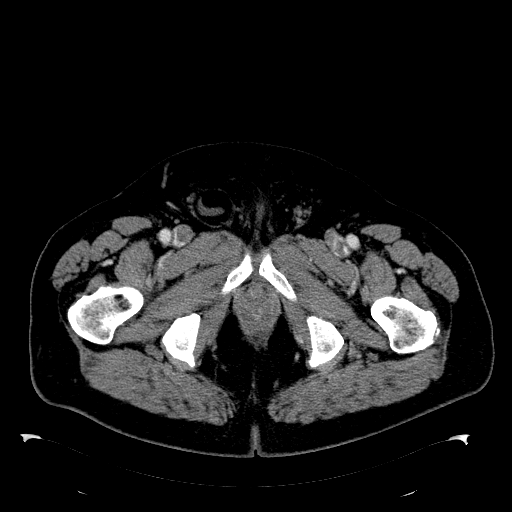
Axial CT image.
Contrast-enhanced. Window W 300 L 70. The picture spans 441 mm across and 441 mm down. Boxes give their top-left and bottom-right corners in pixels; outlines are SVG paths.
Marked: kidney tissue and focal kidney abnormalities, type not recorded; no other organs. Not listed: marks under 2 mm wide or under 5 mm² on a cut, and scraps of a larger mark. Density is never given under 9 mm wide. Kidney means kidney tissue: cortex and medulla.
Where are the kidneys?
The slice lies below the level of the kidneys, by about 22 cm; no kidney tissue is cut.
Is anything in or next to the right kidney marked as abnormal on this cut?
No.
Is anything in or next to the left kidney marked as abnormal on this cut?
No.